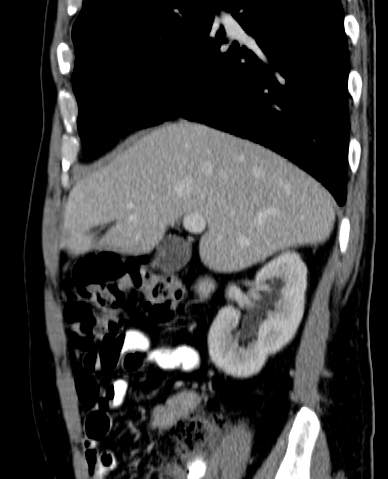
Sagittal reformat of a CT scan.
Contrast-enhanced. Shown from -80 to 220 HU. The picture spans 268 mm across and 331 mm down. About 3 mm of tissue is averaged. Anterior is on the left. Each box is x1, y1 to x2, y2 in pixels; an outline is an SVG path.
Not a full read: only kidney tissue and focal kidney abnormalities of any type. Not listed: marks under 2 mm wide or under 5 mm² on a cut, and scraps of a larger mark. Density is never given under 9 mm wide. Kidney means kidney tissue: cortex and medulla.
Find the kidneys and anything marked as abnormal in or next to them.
Right kidney x1=206 y1=250 x2=309 y2=382.
No focal abnormality is marked in the right kidney on this image.